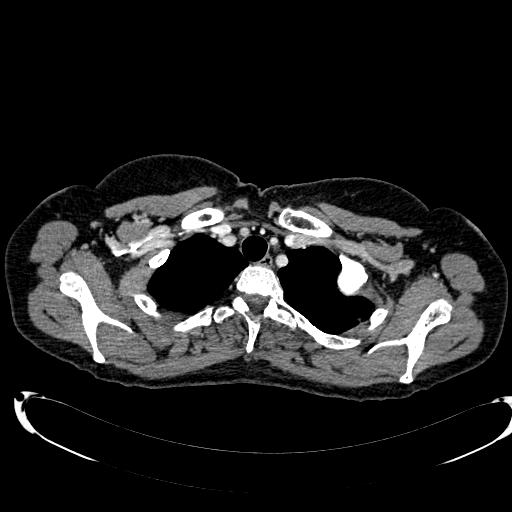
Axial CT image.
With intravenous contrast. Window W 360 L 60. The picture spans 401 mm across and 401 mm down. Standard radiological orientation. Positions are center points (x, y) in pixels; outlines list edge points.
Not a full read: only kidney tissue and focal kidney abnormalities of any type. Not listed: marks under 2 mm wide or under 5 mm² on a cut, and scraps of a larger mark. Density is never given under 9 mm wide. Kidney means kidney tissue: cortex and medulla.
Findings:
No kidney is on this slice, which lies about 25 cm above the level of the kidneys.